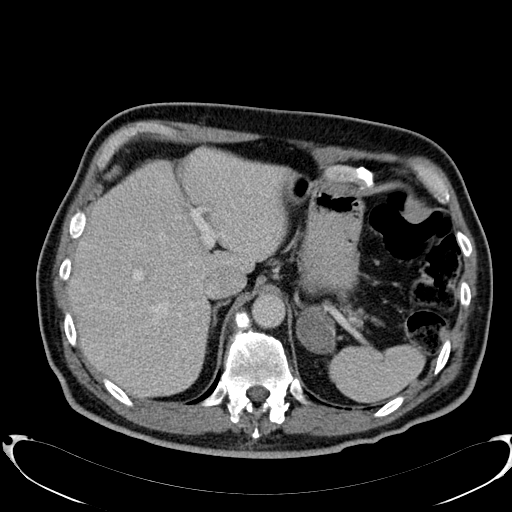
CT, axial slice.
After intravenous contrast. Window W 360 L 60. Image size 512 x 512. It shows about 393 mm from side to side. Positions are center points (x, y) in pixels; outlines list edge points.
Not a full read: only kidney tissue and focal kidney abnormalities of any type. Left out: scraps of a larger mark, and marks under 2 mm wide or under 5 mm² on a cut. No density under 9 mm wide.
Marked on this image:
No kidney is on this slice, which lies about 3 cm above the level of the kidneys.